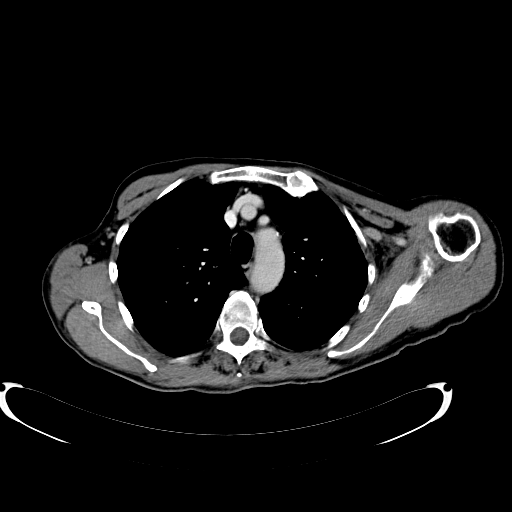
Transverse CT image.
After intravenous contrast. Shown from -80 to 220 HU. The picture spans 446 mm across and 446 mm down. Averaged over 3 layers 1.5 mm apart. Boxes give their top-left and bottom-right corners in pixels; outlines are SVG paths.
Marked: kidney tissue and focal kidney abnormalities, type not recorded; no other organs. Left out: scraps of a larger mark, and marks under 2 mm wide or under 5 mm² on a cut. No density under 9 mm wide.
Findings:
This slice is about 22 cm above the level of the kidneys and shows no kidney.